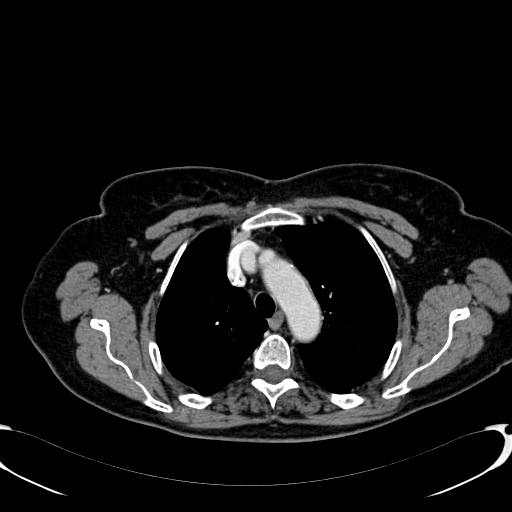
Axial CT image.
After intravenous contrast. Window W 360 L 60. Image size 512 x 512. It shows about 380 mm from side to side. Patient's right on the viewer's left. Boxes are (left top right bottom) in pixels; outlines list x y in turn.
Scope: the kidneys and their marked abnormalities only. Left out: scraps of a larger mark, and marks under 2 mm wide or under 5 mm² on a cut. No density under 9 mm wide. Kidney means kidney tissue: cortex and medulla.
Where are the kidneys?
The slice lies above the level of the kidneys, by roughly 20 cm; no kidney tissue is cut.
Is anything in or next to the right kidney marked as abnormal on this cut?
No.
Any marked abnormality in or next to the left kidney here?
No.